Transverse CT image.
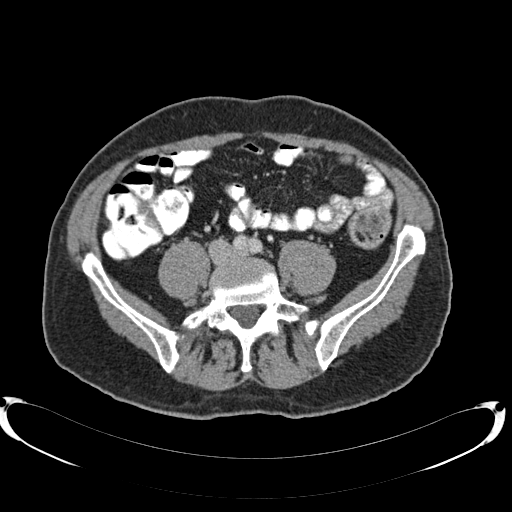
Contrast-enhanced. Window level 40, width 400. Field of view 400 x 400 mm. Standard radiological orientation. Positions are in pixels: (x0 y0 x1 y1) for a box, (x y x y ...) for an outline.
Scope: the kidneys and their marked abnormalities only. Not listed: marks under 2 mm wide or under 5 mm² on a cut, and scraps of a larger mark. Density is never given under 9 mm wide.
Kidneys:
No kidney is on this slice, which lies roughly 4 cm below the level of the kidneys.